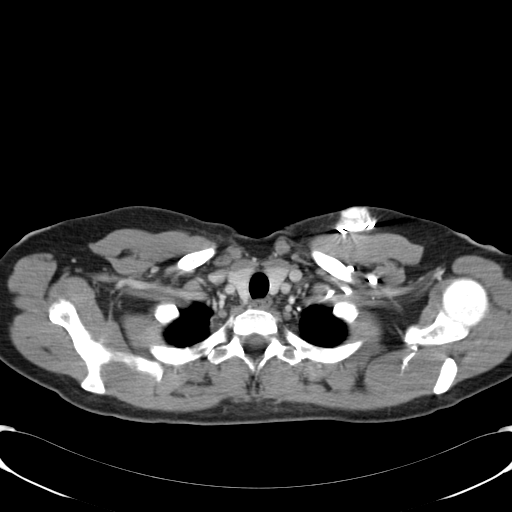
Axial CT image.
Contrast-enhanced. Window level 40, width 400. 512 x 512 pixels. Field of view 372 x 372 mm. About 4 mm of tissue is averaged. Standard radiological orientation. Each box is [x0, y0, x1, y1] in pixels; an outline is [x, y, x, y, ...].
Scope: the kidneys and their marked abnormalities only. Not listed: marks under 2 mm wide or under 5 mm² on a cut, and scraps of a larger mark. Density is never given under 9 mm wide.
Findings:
No kidney is on this slice, which lies roughly 21 cm above the level of the kidneys.